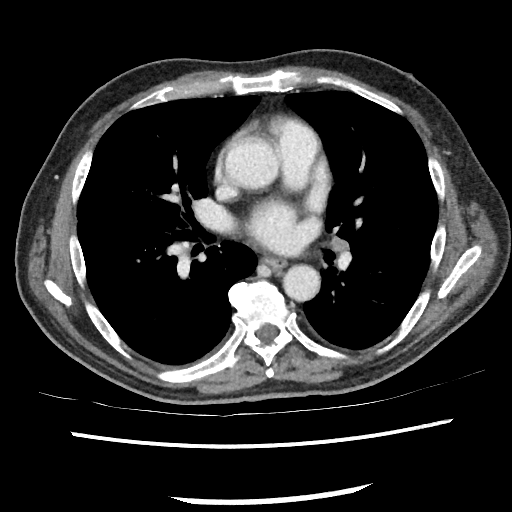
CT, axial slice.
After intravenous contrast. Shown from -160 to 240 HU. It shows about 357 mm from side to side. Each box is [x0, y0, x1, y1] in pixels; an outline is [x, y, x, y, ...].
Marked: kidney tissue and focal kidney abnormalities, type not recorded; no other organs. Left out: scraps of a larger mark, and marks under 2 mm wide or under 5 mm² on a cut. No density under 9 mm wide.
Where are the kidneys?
The slice lies above the level of the kidneys, by roughly 12 cm; no kidney tissue is cut.
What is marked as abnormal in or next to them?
None.